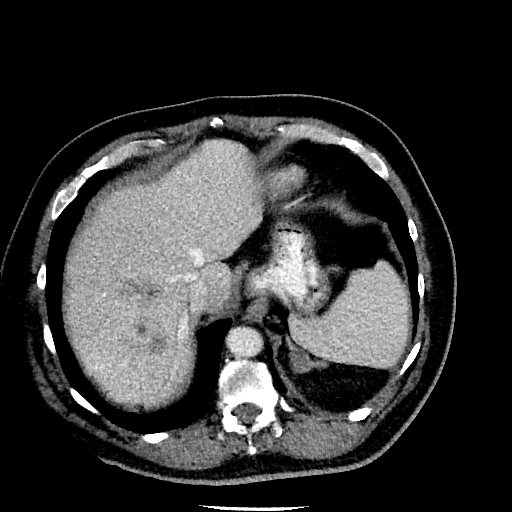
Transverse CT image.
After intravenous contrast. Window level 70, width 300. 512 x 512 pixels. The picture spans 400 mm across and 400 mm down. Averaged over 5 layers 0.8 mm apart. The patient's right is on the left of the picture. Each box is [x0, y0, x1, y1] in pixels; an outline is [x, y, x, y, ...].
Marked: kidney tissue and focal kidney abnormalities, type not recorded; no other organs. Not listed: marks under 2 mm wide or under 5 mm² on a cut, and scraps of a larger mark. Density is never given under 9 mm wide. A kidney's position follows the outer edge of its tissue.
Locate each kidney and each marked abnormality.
No kidney is on this slice, which lies less than 3 cm above the level of the kidney.